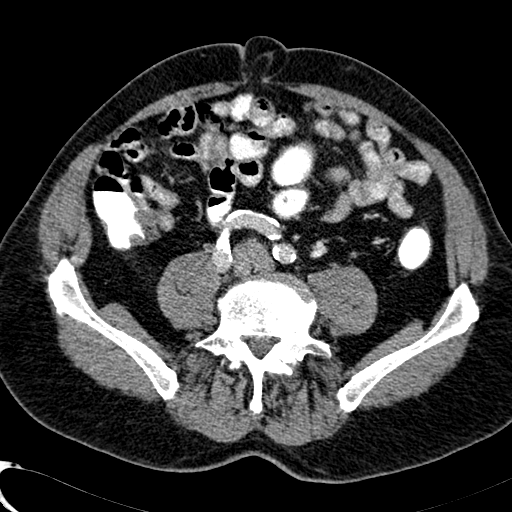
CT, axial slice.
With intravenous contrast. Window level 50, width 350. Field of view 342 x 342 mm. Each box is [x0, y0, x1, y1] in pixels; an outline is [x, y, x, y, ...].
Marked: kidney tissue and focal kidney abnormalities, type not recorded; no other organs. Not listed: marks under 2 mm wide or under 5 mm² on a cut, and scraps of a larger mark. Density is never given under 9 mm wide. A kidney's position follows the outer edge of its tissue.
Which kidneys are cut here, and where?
This slice is about 3 cm below the level of the kidneys and shows no kidney.
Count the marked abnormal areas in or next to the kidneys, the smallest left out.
None.